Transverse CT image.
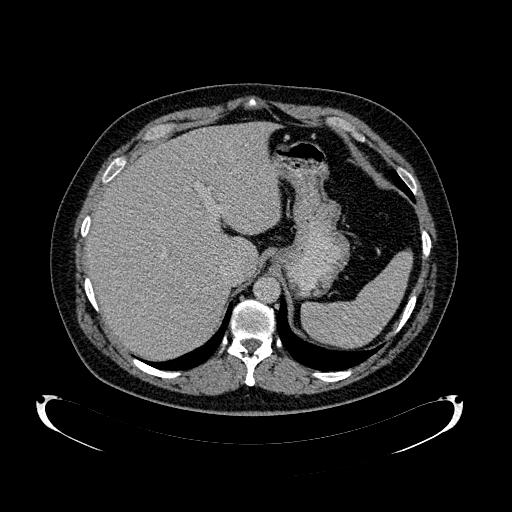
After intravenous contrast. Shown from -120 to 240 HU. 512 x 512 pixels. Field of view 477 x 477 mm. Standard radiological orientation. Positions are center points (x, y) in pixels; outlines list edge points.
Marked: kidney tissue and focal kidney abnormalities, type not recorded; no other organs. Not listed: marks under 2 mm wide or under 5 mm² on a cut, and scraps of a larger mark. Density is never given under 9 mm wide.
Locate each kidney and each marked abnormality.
No kidney is on this slice, which lies about 3 cm above the level of the kidneys.